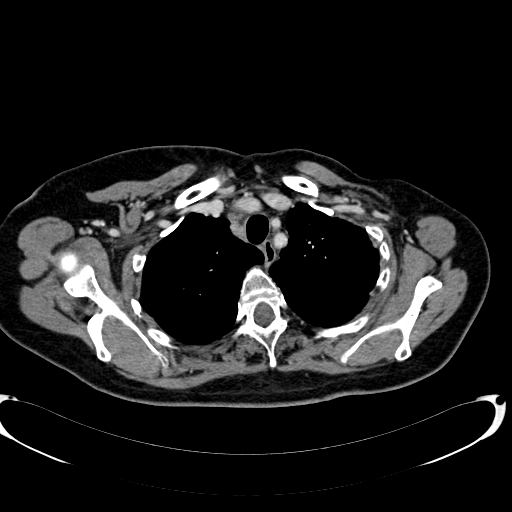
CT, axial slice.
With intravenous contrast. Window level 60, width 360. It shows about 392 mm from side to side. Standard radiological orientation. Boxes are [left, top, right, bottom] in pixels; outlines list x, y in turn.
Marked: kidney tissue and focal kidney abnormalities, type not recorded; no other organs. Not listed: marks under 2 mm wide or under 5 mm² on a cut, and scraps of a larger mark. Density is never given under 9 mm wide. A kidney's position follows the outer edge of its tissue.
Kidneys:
No kidney is on this slice, which lies about 22 cm above the level of the kidneys.